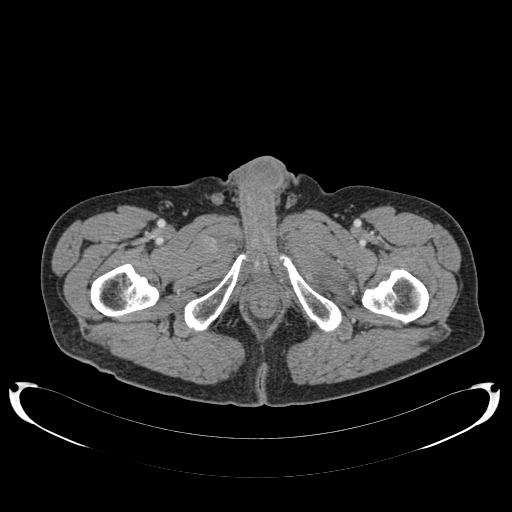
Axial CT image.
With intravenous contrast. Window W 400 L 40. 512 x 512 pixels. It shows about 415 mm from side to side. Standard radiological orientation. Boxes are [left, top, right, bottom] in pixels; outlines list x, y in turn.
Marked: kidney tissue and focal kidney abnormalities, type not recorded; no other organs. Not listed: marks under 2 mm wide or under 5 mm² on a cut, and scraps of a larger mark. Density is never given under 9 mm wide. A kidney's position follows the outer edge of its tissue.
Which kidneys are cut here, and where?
This slice is roughly 24 cm below the level of the kidneys and shows no kidney.
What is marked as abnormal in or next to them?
None.